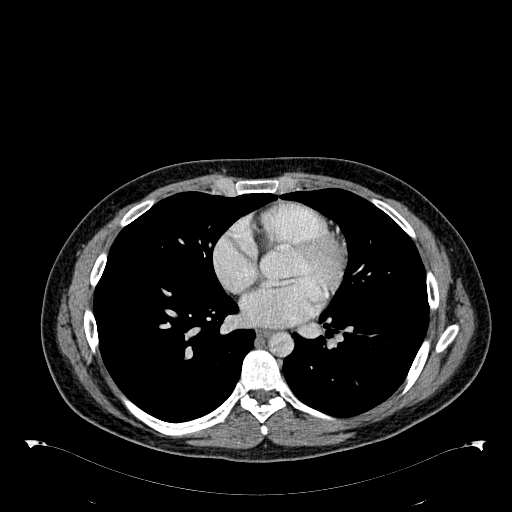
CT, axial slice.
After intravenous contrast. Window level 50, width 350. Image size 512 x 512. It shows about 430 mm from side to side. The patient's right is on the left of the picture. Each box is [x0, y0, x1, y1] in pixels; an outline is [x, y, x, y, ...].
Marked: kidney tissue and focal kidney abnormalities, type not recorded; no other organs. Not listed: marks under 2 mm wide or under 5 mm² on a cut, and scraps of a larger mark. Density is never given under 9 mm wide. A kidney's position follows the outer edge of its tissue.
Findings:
The slice lies above the level of the kidneys, by roughly 12 cm; no kidney tissue is cut.